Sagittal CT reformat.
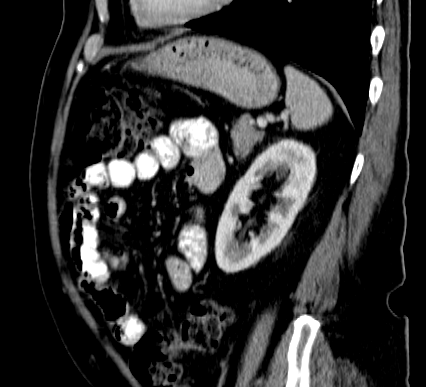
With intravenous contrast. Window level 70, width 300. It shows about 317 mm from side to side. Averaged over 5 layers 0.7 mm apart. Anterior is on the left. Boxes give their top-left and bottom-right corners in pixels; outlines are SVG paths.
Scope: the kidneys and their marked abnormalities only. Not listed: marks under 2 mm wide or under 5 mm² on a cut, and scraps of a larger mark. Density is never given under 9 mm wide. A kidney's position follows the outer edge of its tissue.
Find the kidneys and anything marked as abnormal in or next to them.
Left kidney tissue: outline M283 139H293L300 142L311 149L315 155L317 172L307 199L303 207L297 214L287 235L276 248L250 268L241 270L239 272H223L219 268L215 256V238L219 220L221 218L222 212L225 208L230 193L238 180L245 174L253 164V162L271 145Z.
The left kidney shows no marked abnormality here.